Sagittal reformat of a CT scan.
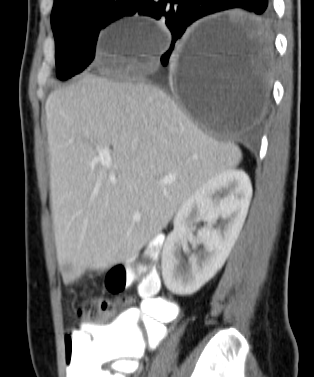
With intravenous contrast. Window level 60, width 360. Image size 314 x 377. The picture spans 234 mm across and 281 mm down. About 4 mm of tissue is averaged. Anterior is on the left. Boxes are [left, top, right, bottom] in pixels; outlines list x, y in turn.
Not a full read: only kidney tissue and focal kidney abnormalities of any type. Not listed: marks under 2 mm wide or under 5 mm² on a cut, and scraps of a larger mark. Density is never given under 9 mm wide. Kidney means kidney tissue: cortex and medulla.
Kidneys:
Right kidney tissue: outline [230, 170, 239, 170, 246, 173, 251, 181, 252, 196, 246, 219, 228, 257, 214, 276, 193, 294, 188, 296, 179, 296, 169, 290, 163, 280, 162, 256, 165, 242, 174, 230, 174, 221, 176, 216, 188, 199, 194, 195, 201, 186, 206, 184, 214, 177].
No focal abnormality is recorded in the right kidney on this cut.